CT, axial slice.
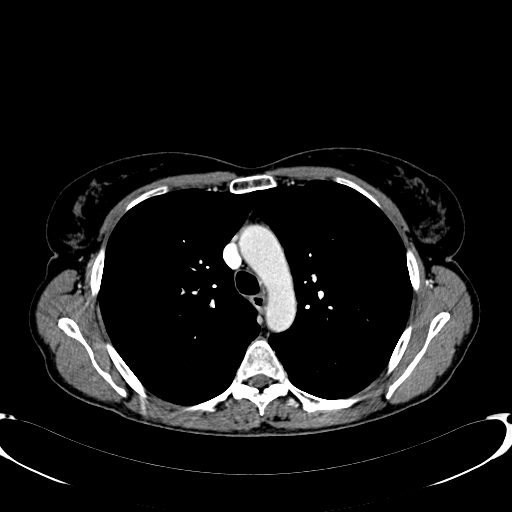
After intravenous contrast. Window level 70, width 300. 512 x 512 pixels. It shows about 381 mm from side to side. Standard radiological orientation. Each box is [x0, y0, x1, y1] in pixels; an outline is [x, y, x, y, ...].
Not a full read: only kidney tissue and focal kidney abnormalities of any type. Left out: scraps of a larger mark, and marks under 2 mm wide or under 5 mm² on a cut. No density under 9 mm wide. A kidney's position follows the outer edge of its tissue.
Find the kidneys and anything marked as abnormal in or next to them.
No kidney is on this slice, which lies about 18 cm above the level of the kidneys.